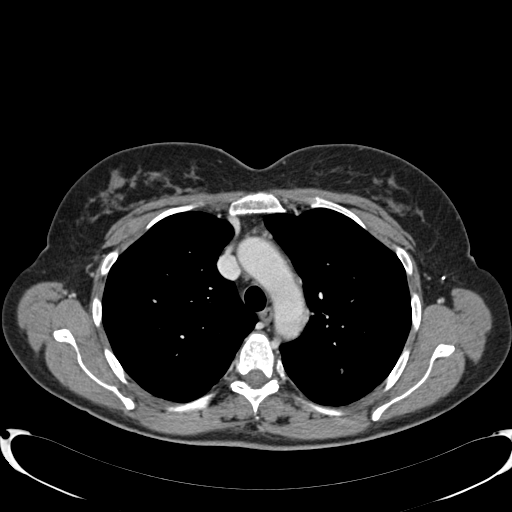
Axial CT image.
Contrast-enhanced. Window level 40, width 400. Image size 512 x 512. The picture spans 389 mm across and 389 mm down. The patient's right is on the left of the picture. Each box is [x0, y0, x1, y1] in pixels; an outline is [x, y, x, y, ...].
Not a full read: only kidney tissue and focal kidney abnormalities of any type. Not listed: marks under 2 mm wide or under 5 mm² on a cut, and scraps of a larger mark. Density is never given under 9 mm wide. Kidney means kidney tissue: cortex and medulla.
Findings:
No kidney is on this slice, which lies roughly 18 cm above the level of the kidneys.